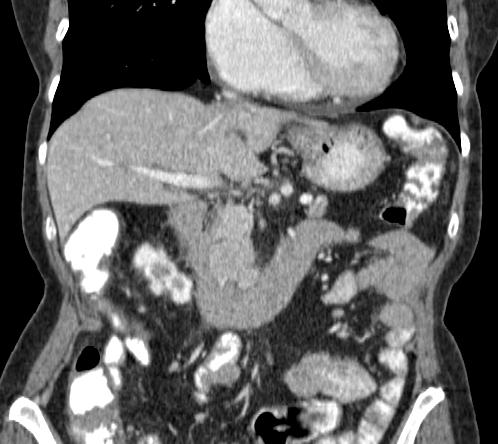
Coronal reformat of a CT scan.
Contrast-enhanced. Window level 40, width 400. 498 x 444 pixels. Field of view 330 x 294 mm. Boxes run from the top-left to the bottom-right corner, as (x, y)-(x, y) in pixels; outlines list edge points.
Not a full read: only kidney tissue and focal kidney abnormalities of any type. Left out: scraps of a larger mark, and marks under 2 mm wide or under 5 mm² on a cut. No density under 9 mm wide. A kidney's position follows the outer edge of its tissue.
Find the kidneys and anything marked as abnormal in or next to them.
Right kidney (133, 245)-(193, 306). The left kidney is not seen on this cut.
The right kidney shows no marked abnormality here.